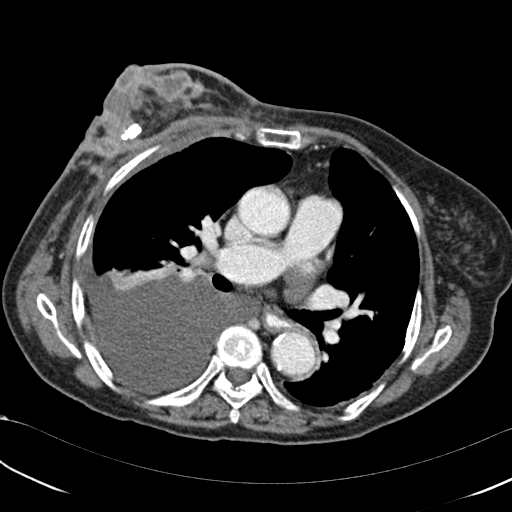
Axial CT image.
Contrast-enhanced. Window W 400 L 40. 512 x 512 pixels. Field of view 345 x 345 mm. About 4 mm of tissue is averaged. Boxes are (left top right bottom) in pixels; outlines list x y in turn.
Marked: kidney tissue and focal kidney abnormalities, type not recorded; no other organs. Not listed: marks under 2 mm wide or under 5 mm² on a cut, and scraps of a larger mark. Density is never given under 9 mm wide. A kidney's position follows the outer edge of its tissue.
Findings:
No kidney is on this slice, which lies roughly 12 cm above the level of the kidney.